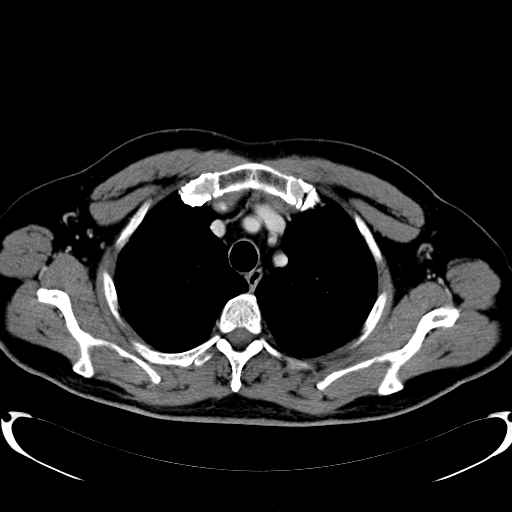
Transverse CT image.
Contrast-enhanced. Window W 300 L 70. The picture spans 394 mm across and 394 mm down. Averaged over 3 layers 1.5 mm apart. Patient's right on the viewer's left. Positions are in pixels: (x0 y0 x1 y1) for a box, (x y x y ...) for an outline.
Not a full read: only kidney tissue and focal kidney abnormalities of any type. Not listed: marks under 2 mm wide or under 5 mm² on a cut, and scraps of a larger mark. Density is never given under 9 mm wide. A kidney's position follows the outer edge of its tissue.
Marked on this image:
The slice lies above the level of the kidneys, by roughly 22 cm; no kidney tissue is cut.